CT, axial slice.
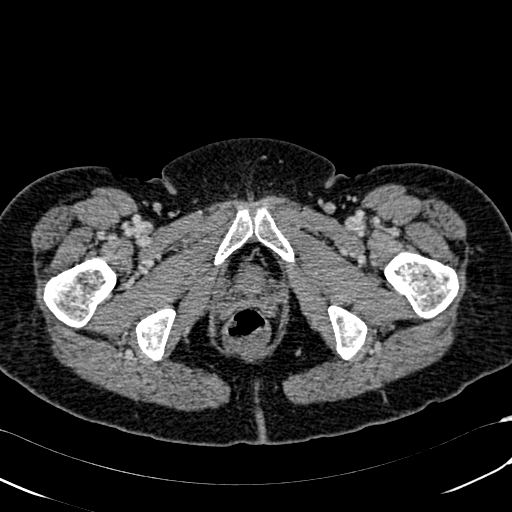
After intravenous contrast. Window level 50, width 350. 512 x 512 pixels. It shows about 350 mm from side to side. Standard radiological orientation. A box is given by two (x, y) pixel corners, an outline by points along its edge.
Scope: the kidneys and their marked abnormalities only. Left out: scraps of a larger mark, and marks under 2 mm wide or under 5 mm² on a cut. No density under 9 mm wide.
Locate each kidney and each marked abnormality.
The slice lies below the level of the kidneys, by about 19 cm; no kidney tissue is cut.